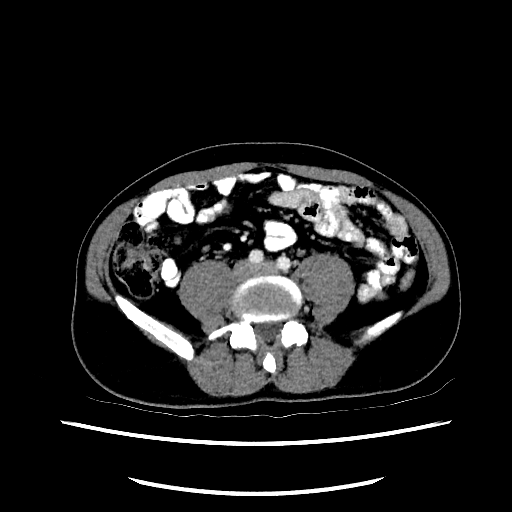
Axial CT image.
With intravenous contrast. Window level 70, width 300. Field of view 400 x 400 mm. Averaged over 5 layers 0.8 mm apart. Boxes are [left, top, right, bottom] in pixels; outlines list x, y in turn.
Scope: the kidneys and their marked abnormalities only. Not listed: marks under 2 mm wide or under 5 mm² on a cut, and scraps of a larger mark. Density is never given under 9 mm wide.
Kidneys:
This slice is about 4 cm below the level of the kidneys and shows no kidney.